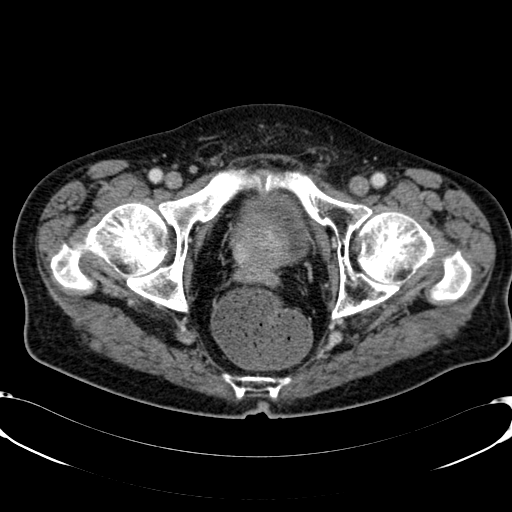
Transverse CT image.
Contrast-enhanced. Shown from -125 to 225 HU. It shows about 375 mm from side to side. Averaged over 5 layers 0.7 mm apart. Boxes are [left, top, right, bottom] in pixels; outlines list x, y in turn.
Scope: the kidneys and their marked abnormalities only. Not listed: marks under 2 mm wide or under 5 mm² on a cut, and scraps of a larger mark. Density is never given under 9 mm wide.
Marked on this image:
No kidney is on this slice, which lies about 18 cm below the level of the kidneys.